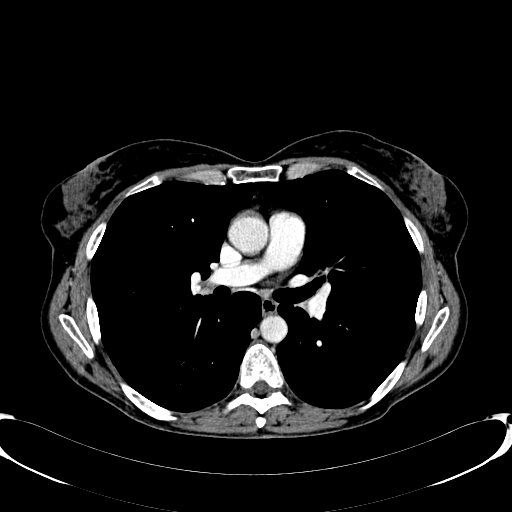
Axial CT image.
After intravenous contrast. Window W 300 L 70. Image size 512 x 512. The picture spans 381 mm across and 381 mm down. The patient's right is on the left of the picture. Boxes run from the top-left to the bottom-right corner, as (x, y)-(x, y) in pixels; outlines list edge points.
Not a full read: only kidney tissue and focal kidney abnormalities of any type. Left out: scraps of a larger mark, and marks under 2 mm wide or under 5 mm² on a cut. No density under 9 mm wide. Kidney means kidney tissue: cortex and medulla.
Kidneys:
This slice is about 14 cm above the level of the kidneys and shows no kidney.